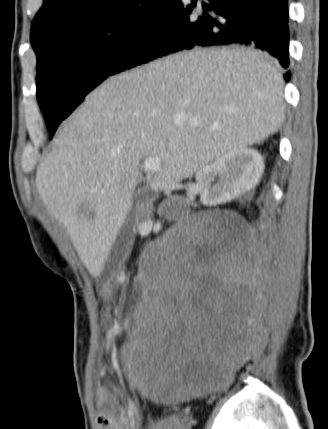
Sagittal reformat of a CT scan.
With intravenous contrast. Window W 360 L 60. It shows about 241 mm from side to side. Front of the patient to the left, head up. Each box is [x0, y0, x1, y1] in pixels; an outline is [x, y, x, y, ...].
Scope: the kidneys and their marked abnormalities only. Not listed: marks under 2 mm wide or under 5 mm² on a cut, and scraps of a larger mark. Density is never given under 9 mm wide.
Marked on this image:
Right kidney tissue: outline [240, 147, 251, 147, 254, 151, 260, 154, 264, 166, 263, 175, 261, 177, 260, 182, 252, 193, 241, 198, 225, 204, 215, 204, 211, 206, 205, 205, 201, 201, 199, 191, 200, 186, 196, 180, 196, 176, 200, 168, 210, 163, 213, 163, 220, 157, 225, 155, 227, 152].
The right kidney shows no marked lesion here.